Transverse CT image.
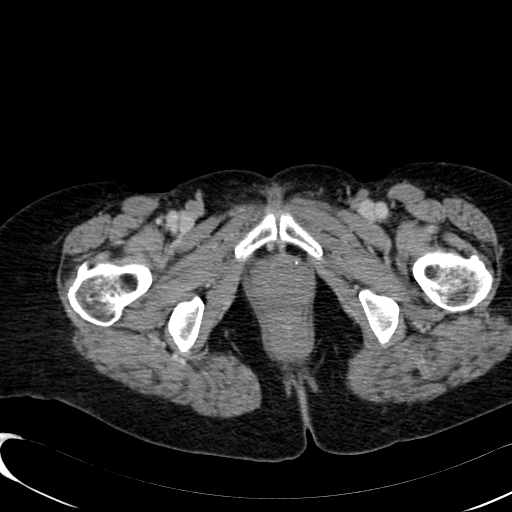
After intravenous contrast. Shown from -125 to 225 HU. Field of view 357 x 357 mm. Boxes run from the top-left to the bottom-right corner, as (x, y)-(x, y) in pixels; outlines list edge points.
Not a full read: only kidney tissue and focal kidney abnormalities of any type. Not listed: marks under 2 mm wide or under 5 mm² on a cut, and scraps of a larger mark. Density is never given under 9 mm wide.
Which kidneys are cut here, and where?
The slice lies below the level of the kidneys, by roughly 20 cm; no kidney tissue is cut.
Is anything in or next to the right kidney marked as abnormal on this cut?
No.
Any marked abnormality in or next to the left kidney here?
No.